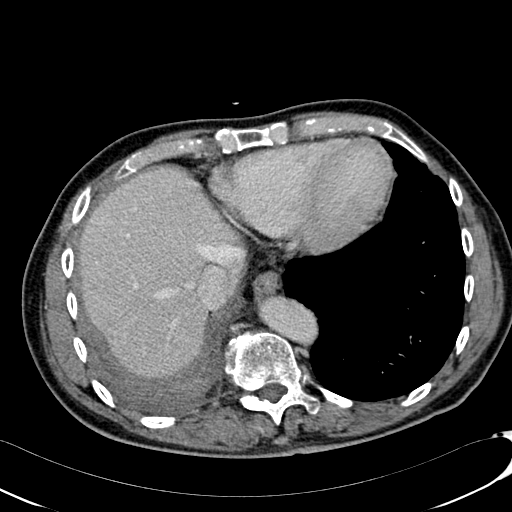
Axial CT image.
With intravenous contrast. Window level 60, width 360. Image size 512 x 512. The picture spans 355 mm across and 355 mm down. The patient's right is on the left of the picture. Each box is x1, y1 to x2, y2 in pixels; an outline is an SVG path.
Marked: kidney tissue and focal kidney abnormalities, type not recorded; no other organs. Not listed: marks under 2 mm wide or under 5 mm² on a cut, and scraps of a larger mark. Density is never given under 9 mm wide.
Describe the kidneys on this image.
This slice is about 5 cm above the level of the kidneys and shows no kidney.